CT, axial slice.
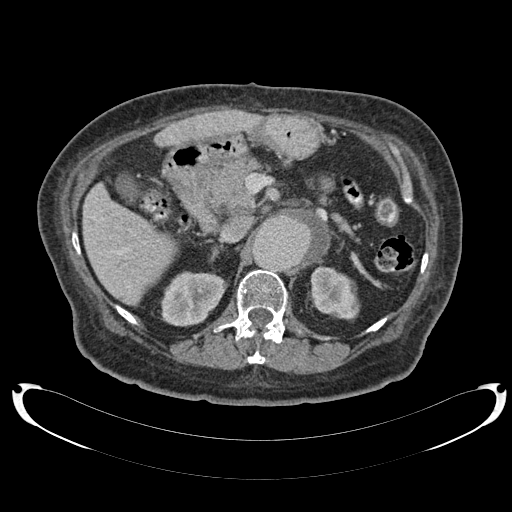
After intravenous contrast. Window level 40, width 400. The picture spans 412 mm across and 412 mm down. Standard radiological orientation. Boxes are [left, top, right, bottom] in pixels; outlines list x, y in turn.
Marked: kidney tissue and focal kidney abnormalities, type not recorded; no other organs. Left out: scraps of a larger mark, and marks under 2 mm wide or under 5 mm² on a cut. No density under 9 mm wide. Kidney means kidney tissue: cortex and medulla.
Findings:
Right kidney tissue: [161, 270, 228, 328]; the slice crosses its upper pole. The left renal parenchyma is at [309, 265, 361, 321]; the slice crosses its upper pole.
- The right kidney has a focal lesion of 6 mm, posteromedial part, at [207, 308, 215, 316].
- Focal lesion of the right kidney, medial part, 7 mm, at [221, 280, 231, 290].
No focal lesion is recorded in the left kidney on this cut.